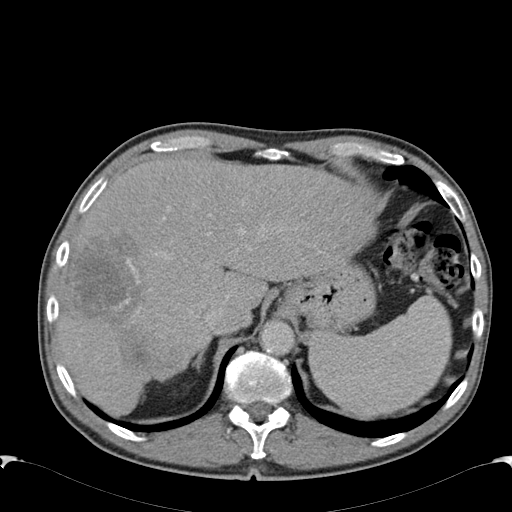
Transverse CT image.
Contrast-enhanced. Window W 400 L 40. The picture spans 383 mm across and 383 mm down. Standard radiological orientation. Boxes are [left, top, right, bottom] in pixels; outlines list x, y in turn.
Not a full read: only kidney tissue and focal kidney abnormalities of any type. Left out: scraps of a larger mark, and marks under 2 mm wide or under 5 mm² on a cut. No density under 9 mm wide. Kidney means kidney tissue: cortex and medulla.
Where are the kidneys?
The slice lies above the level of the kidneys, by less than 3 cm; no kidney tissue is cut.
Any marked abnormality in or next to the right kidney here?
No.
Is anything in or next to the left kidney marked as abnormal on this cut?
No.